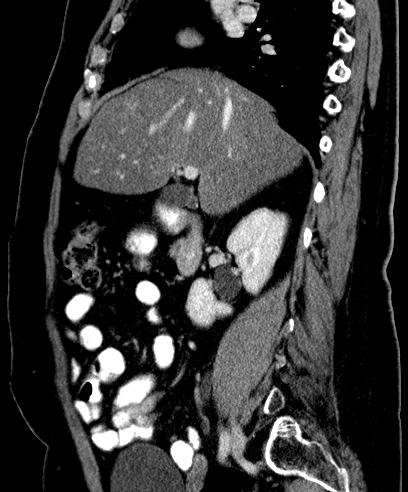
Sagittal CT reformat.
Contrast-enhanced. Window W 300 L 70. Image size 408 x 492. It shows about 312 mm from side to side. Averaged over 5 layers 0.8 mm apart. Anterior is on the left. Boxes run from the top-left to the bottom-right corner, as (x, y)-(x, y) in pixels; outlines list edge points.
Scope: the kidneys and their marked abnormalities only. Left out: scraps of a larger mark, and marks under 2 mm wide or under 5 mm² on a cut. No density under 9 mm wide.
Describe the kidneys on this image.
Right kidney tissue: in two parts, outline (198, 278) (204, 278) (212, 284) (214, 289) (213, 296) (217, 302) (227, 303) (231, 306) (229, 313) (217, 316) (208, 326) (201, 326) (193, 323) (187, 312) (188, 297) (191, 292) (193, 283) and outline (260, 208) (266, 208) (284, 213) (287, 219) (287, 228) (269, 276) (260, 290) (257, 293) (252, 293) (246, 287) (243, 286) (243, 271) (239, 267) (236, 258) (227, 247) (227, 241) (238, 224) (256, 209).